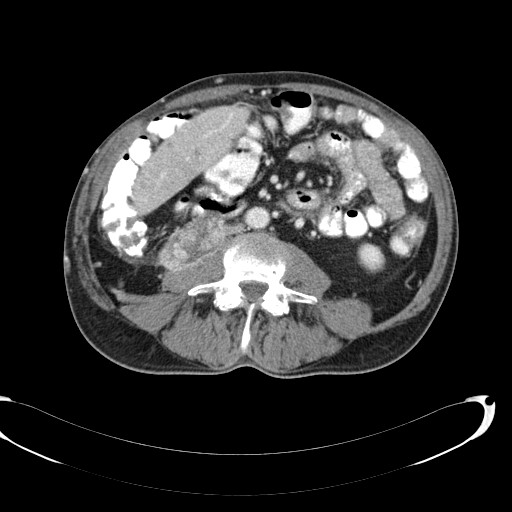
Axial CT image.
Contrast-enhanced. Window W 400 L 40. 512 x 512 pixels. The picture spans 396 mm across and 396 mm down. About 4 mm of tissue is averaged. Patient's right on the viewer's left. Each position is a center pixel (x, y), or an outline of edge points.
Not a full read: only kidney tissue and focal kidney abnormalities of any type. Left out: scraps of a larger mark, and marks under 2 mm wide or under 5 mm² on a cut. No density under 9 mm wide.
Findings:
No right kidney on this image. Left kidney tissue: outline (366, 243) (374, 244) (375, 246) (379, 248) (381, 254) (384, 257) (384, 264) (381, 268) (376, 270) (367, 269) (362, 264) (361, 260) (359, 259) (359, 248) (361, 247) (362, 244), at the level of its lower pole.
No focal abnormality is marked in the left kidney on this image.